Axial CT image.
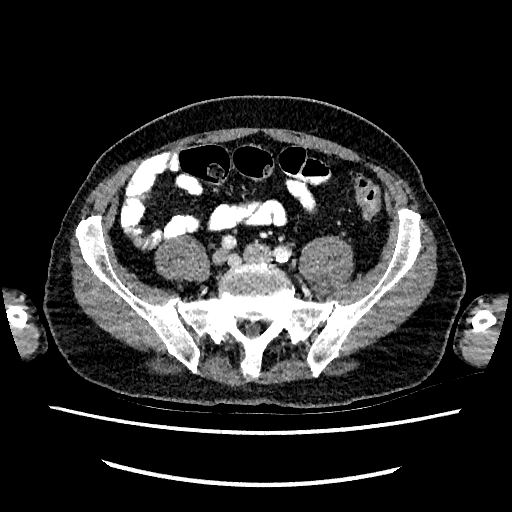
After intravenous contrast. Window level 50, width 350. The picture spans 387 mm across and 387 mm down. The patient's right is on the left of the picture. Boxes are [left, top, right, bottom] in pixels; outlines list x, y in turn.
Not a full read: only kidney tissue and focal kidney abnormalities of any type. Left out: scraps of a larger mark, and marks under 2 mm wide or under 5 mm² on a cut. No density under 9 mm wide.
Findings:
No kidney is on this slice, which lies about 8 cm below the level of the kidney.